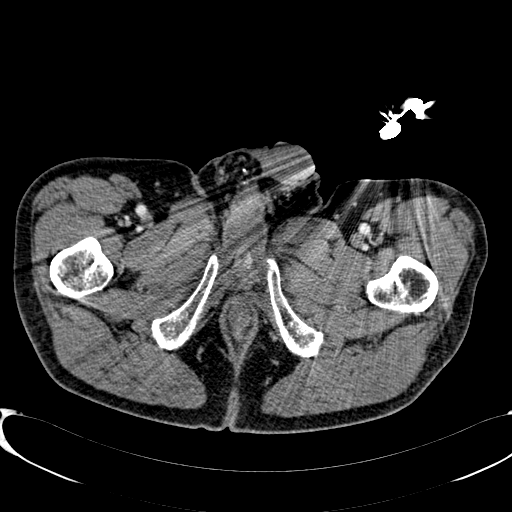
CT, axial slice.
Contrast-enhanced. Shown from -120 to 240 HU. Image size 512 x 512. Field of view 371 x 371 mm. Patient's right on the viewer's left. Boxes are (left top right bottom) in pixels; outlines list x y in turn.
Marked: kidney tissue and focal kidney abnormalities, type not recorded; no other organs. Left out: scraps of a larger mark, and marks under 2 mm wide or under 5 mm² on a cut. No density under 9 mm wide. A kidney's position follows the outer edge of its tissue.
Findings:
No kidney is on this slice, which lies roughly 24 cm below the level of the kidneys.